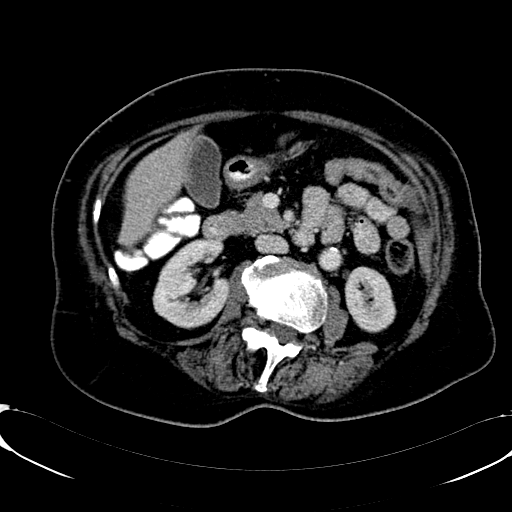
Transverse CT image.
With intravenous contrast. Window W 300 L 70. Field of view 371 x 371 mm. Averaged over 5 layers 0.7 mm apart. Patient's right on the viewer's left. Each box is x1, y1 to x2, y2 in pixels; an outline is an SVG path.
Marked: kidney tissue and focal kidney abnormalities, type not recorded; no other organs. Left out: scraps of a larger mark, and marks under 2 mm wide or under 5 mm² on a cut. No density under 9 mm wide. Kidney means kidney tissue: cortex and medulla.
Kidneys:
Right kidney tissue: x1=151 y1=237 x2=232 y2=330; the slice crosses its middle third. Left kidney tissue: x1=343 y1=265 x2=398 y2=334; the slice crosses its lower third.
No focal lesion is recorded in either kidney on this cut.